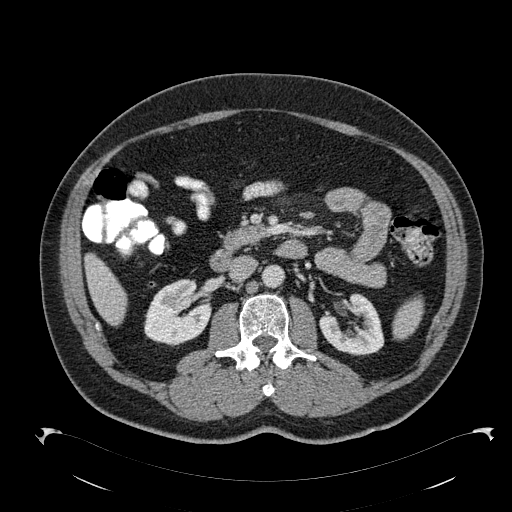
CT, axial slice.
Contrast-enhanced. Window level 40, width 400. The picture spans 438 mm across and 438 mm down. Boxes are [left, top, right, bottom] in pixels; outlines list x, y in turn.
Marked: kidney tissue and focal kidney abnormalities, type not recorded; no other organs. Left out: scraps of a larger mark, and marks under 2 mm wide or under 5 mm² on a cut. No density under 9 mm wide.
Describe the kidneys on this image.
Right kidney tissue: [143, 278, 213, 346], at the level of its middle third. Left kidney tissue: [319, 293, 386, 356], at the level of its middle third.
No focal abnormality is marked in the left kidney on this image.